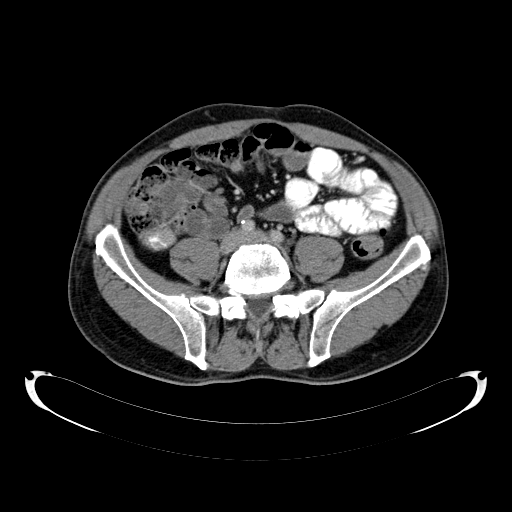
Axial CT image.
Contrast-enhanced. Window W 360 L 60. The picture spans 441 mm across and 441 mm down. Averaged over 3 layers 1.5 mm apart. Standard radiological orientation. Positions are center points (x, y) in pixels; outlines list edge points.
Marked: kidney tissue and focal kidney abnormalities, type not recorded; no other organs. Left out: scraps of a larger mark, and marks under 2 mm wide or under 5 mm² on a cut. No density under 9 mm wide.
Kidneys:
The slice lies below the level of the kidneys, by about 4 cm; no kidney tissue is cut.